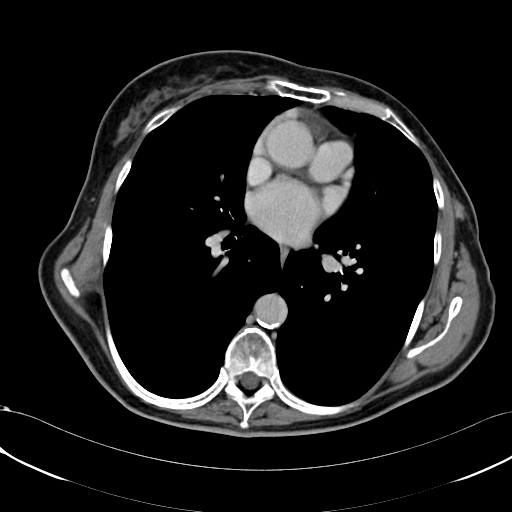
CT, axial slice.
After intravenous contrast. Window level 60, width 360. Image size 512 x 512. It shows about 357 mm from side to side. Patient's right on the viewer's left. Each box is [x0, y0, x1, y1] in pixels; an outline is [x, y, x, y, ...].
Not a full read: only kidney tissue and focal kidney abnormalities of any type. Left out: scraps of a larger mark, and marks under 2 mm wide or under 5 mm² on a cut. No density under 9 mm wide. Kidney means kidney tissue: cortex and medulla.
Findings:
This slice is roughly 15 cm above the level of the kidneys and shows no kidney.